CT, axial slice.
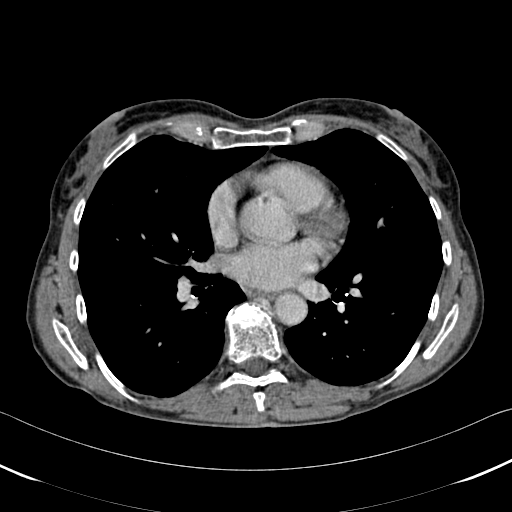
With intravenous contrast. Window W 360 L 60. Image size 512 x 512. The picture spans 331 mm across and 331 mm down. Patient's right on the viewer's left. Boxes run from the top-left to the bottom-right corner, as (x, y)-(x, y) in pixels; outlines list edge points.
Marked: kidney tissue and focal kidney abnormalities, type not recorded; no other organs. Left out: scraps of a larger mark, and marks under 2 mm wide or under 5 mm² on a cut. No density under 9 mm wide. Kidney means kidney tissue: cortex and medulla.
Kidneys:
This slice is about 11 cm above the level of the kidneys and shows no kidney.